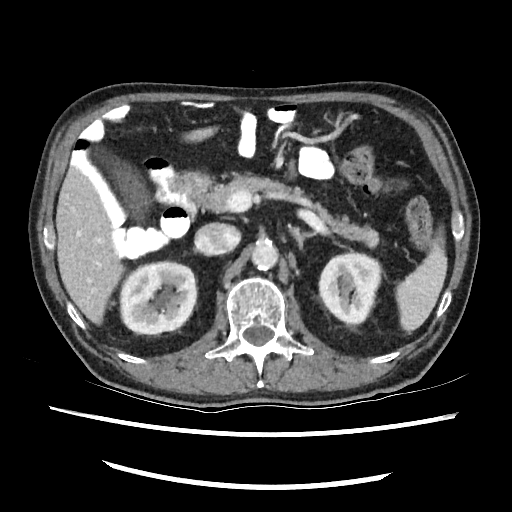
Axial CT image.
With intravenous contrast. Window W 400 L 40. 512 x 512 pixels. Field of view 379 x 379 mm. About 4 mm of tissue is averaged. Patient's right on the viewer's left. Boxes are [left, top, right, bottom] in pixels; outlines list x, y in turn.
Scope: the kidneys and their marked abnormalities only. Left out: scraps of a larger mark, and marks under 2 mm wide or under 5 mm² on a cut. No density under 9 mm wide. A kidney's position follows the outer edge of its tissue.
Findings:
Right kidney tissue: outline [162, 262, 178, 263, 179, 265, 188, 267, 190, 269, 190, 271, 195, 276, 196, 280, 196, 305, 194, 306, 192, 315, 180, 328, 177, 328, 174, 331, 163, 331, 159, 334, 153, 335, 139, 334, 138, 332, 132, 331, 130, 328, 128, 328, 123, 320, 122, 290, 124, 282, 132, 273, 139, 269, 140, 267]; the slice crosses its upper pole. Left kidney tissue: outline [344, 254, 366, 255, 367, 257, 374, 259, 381, 269, 380, 282, 378, 283, 376, 290, 374, 291, 372, 308, 370, 309, 365, 319, 361, 323, 357, 324, 344, 323, 338, 319, 327, 308, 326, 304, 322, 299, 322, 296, 320, 295, 320, 277, 322, 276, 324, 267, 332, 258], at the level of its upper pole.
No focal lesion is recorded in either kidney on this cut.